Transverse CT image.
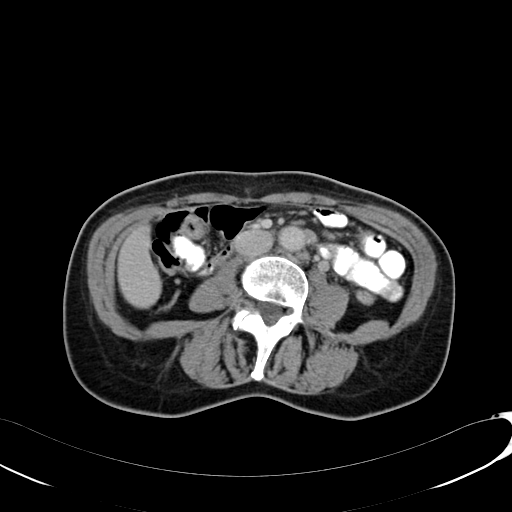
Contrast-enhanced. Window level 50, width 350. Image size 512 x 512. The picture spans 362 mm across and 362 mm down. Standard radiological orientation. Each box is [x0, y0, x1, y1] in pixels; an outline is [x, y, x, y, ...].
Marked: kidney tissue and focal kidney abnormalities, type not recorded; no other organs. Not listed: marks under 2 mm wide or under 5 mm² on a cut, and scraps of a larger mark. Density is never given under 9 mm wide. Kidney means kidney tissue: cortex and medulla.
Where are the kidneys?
The slice lies below the level of the kidneys, by less than 3 cm; no kidney tissue is cut.
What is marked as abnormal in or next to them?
None.